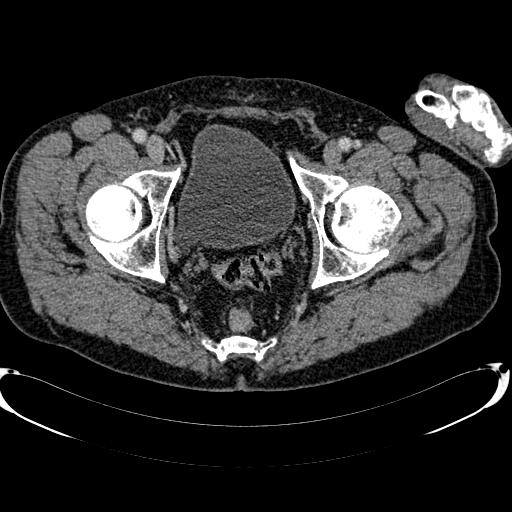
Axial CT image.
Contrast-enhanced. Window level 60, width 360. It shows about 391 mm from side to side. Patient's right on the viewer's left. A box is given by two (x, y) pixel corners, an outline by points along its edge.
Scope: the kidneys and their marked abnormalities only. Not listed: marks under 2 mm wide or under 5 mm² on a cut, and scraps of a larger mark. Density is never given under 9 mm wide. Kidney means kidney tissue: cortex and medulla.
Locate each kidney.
No kidney is on this slice, which lies roughly 16 cm below the level of the kidneys.
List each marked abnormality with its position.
None.